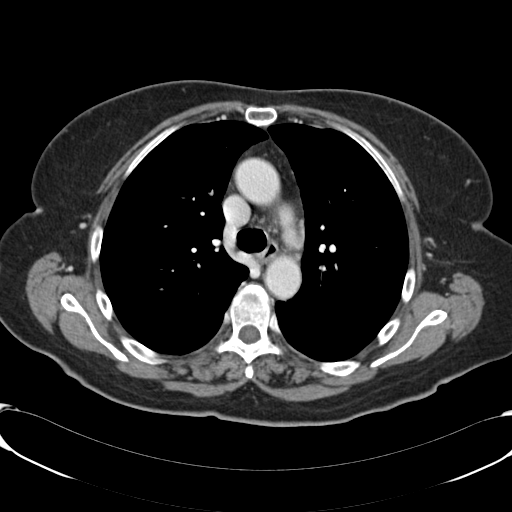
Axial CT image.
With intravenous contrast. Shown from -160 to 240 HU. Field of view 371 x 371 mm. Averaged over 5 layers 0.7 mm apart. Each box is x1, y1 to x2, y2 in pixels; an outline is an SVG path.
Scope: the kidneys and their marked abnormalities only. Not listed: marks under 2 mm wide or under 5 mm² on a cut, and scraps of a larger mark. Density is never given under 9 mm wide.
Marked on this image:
No kidney is on this slice, which lies roughly 15 cm above the level of the kidneys.